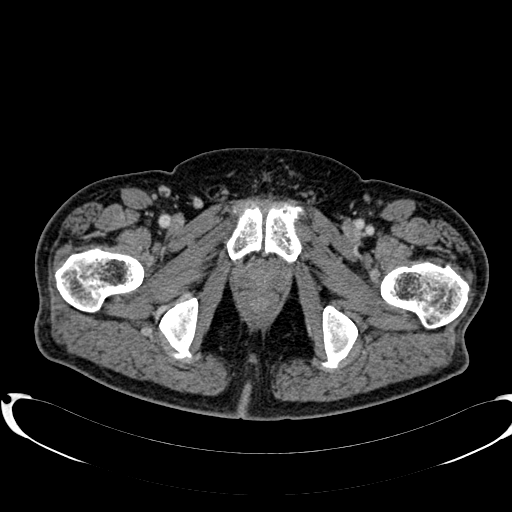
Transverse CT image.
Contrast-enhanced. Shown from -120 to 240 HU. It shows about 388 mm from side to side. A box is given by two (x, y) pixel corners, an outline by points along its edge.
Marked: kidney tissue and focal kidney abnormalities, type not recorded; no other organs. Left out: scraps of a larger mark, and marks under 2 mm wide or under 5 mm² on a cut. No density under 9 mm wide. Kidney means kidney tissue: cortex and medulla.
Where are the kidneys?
The slice lies below the level of the kidneys, by about 18 cm; no kidney tissue is cut.
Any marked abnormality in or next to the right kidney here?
No.
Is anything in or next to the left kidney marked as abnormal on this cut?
No.